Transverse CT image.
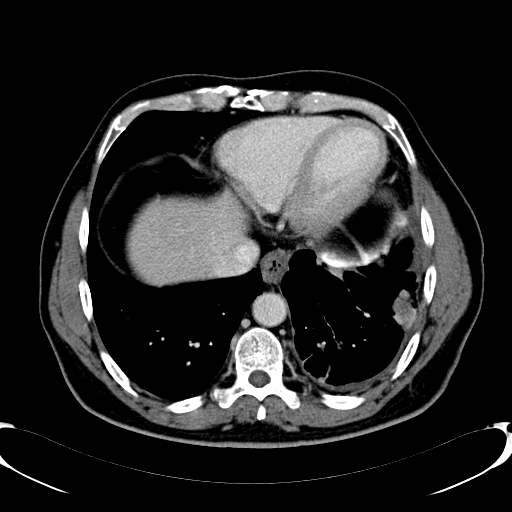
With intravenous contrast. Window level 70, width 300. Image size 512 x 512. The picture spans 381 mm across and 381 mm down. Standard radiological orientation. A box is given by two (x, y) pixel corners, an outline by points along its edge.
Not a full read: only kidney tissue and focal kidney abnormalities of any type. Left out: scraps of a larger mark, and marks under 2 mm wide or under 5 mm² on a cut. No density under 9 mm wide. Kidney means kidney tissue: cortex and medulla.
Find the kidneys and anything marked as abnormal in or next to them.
This slice is about 8 cm above the level of the kidneys and shows no kidney.